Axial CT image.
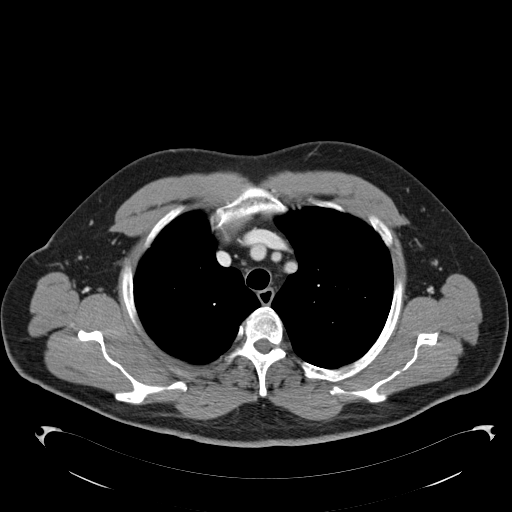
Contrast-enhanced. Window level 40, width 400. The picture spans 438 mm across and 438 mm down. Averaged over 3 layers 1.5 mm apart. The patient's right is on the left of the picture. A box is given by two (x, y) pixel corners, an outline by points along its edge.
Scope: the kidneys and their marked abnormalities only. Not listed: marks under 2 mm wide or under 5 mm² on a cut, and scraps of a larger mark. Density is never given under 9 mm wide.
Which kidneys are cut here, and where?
The slice lies above the level of the kidneys, by about 23 cm; no kidney tissue is cut.
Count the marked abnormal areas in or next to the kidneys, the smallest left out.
None.